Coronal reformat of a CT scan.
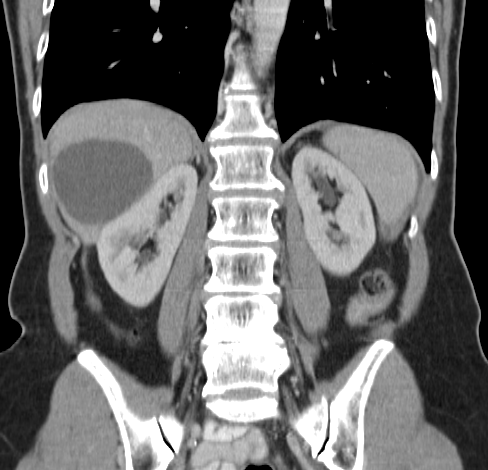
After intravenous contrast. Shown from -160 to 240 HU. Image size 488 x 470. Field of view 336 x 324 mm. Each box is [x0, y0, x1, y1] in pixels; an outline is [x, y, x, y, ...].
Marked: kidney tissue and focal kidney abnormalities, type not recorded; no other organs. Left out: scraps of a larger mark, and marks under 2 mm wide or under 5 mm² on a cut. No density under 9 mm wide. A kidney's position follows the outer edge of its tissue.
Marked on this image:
Right kidney tissue: outline [178, 165, 190, 165, 193, 167, 197, 174, 197, 185, 192, 212, 180, 240, 180, 243, 172, 258, 165, 281, 158, 290, 156, 296, 149, 304, 145, 306, 136, 306, 130, 304, 124, 298, 122, 298, 105, 278, 98, 256, 99, 237, 101, 231, 107, 224, 118, 218, 143, 197, 154, 186, 163, 174, 175, 168]. Left kidney tissue: outline [303, 148, 316, 148, 333, 157, 344, 165, 358, 178, 359, 182, 368, 196, 375, 224, 375, 242, 358, 267, 348, 275, 337, 275, 330, 273, 325, 269, 317, 259, 307, 239, 304, 225, 304, 216, 292, 178, 293, 163, 298, 153].
No focal abnormality is marked in either kidney on this image.